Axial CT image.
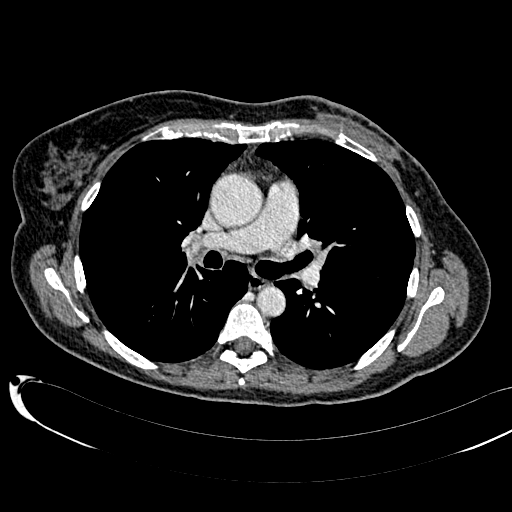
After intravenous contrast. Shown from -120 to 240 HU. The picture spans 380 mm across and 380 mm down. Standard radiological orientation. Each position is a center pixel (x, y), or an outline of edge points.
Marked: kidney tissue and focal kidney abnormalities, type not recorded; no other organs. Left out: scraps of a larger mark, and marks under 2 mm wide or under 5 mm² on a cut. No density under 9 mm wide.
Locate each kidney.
The slice lies above the level of the kidneys, by roughly 14 cm; no kidney tissue is cut.
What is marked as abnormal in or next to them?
None.